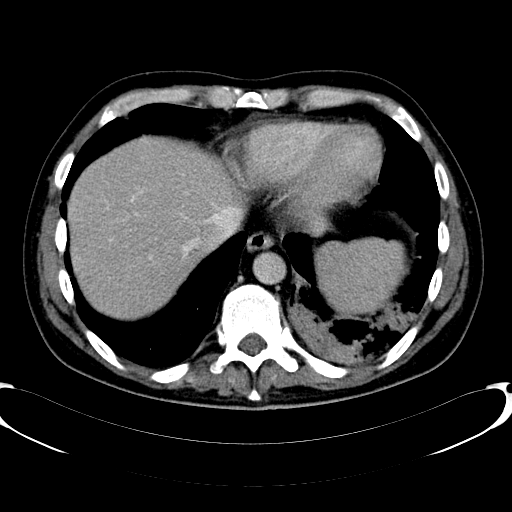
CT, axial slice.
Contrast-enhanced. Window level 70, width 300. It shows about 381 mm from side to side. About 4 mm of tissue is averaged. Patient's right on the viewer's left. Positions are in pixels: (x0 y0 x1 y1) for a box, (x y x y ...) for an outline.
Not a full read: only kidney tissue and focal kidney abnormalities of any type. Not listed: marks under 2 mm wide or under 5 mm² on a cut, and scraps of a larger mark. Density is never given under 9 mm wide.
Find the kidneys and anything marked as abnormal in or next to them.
No kidney is on this slice, which lies about 4 cm above the level of the kidneys.